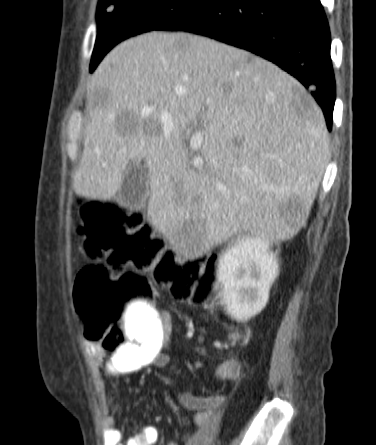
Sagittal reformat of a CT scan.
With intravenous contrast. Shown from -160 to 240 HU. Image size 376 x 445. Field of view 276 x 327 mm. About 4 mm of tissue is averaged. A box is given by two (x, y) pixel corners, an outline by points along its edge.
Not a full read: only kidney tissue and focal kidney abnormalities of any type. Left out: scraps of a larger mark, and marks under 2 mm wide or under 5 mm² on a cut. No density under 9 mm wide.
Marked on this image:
The right renal parenchyma is at (215, 234)-(279, 324).
No focal abnormality is marked in the right kidney on this image.